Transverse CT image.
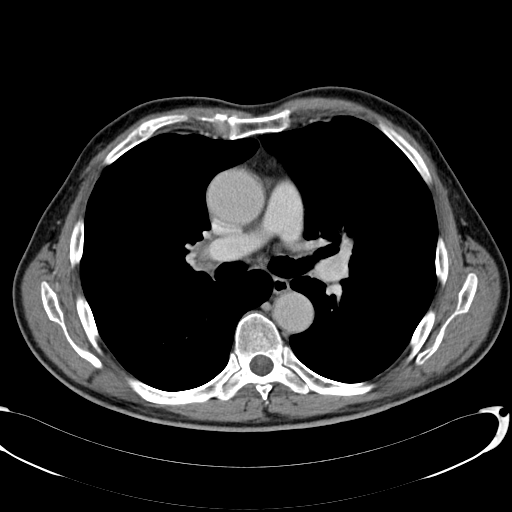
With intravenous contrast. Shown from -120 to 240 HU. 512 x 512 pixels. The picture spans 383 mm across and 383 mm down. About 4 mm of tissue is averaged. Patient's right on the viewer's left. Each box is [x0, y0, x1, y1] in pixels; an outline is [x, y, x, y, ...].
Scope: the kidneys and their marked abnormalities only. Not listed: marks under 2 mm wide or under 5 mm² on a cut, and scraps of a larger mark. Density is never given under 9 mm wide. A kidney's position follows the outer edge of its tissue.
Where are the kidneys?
The slice lies above the level of the kidneys, by about 17 cm; no kidney tissue is cut.
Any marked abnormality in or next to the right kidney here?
No.
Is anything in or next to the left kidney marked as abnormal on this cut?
No.